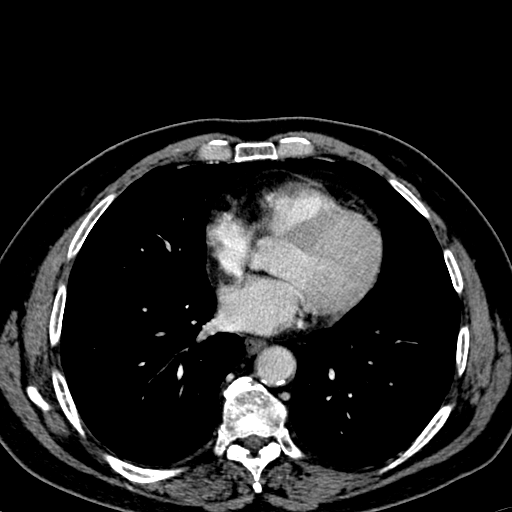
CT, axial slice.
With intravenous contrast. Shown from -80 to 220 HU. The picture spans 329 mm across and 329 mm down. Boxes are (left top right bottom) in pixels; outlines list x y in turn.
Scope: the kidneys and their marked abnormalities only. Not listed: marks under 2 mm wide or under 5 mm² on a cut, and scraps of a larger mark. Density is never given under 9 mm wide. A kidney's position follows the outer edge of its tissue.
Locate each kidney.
This slice is about 8 cm above the level of the kidneys and shows no kidney.
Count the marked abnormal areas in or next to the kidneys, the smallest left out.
None.